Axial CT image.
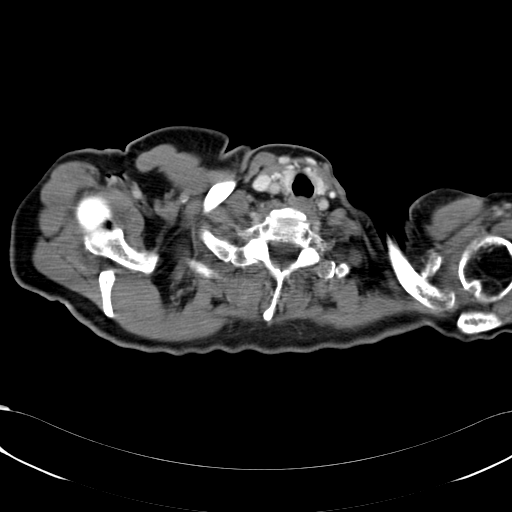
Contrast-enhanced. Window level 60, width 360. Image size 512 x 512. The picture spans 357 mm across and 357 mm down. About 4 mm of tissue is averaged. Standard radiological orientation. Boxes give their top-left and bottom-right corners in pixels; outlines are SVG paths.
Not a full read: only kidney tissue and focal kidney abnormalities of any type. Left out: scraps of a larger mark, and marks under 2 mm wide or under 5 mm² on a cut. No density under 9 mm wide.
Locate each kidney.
No kidney is on this slice, which lies about 28 cm above the level of the kidneys.
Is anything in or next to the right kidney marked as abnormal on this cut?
No.
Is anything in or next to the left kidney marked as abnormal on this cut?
No.